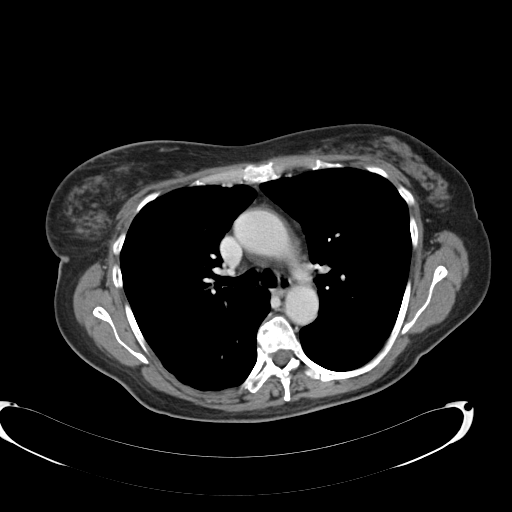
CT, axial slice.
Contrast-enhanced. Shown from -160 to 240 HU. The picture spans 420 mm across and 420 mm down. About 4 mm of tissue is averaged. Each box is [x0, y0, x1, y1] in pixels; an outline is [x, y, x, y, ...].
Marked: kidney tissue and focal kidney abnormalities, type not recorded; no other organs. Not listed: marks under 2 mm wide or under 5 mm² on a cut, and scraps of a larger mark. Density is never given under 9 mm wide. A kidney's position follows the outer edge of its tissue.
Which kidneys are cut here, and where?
This slice is roughly 16 cm above the level of the kidneys and shows no kidney.
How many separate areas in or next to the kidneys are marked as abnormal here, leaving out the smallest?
None.